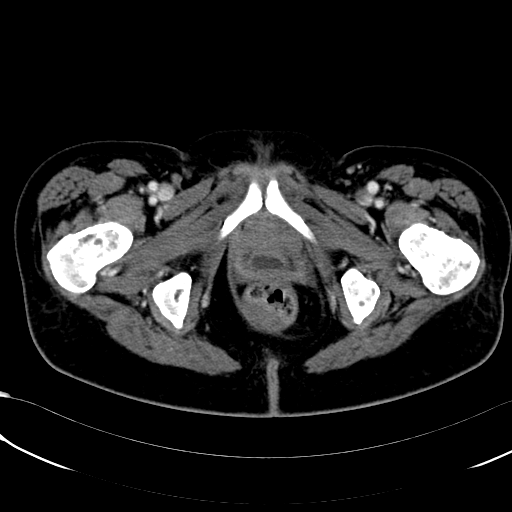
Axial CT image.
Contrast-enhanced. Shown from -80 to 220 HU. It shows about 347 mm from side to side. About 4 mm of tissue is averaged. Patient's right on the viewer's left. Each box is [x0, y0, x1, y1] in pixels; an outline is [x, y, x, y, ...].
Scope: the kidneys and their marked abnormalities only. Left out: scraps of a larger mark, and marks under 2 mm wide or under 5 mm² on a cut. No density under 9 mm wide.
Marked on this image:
This slice is about 18 cm below the level of the kidneys and shows no kidney.